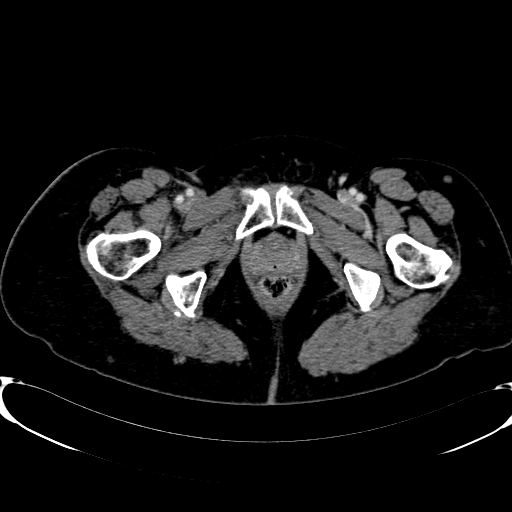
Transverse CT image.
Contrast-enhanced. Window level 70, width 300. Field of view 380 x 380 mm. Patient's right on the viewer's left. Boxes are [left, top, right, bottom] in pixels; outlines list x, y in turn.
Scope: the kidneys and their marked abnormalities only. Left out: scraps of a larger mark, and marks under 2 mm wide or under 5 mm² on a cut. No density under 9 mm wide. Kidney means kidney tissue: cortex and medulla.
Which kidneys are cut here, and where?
This slice is roughly 19 cm below the level of the kidneys and shows no kidney.
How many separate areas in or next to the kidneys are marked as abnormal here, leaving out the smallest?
None.